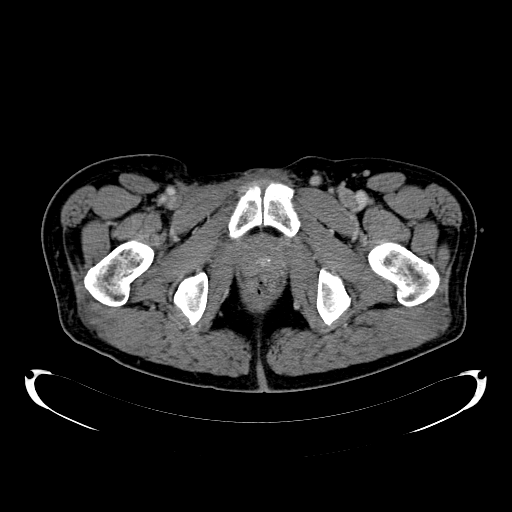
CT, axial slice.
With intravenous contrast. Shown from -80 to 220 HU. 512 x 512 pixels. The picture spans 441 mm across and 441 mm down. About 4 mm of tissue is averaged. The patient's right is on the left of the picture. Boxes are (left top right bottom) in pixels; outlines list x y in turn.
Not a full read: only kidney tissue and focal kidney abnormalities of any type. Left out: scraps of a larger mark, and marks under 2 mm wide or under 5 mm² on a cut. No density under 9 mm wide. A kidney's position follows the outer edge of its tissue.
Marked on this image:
This slice is about 18 cm below the level of the kidneys and shows no kidney.